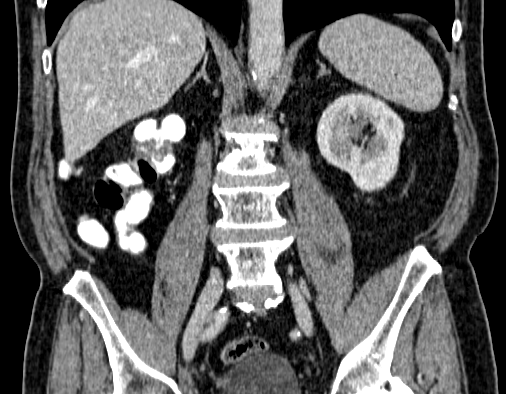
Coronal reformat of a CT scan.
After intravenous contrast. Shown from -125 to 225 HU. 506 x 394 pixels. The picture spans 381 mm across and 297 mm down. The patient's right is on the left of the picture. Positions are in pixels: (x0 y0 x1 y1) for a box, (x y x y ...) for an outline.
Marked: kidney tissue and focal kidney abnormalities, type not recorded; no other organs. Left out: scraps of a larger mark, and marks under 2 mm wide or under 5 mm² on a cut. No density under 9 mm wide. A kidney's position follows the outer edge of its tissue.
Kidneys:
No right kidney on this image. Left kidney tissue: outline (344 94 368 94 372 97 377 98 390 107 401 118 401 120 404 123 404 139 400 148 399 169 396 172 396 175 392 181 384 189 381 189 379 191 373 191 372 193 363 193 355 185 352 178 345 171 331 165 320 153 317 141 317 129 320 118 324 110 330 103).
No lesion is recorded in the left kidney on this cut.